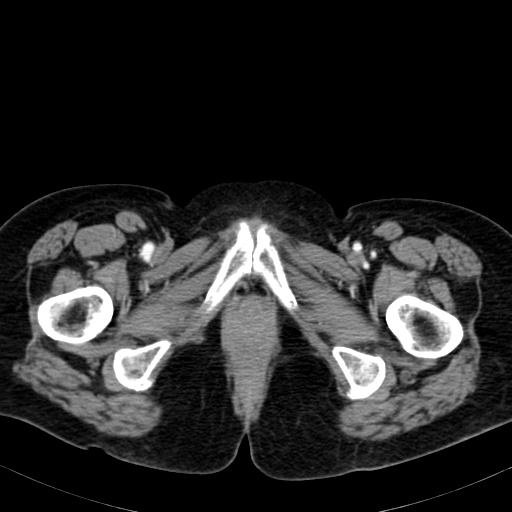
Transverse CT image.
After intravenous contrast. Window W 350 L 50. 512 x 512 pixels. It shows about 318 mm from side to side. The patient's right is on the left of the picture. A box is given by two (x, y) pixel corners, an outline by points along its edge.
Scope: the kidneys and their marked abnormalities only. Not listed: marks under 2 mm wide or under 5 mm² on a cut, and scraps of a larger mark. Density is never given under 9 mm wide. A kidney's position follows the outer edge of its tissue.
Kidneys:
This slice is roughly 23 cm below the level of the kidneys and shows no kidney.